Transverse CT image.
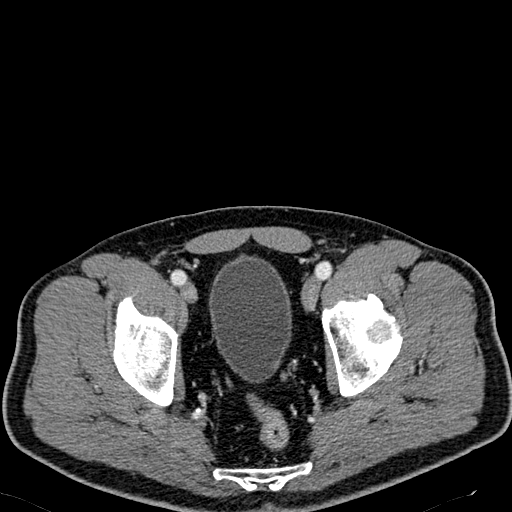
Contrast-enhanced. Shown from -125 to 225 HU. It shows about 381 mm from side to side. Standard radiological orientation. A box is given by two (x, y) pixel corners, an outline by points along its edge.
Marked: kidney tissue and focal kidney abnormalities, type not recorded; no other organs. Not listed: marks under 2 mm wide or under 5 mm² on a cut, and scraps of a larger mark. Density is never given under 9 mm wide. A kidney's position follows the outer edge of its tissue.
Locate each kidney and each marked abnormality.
This slice is about 17 cm below the level of the kidneys and shows no kidney.